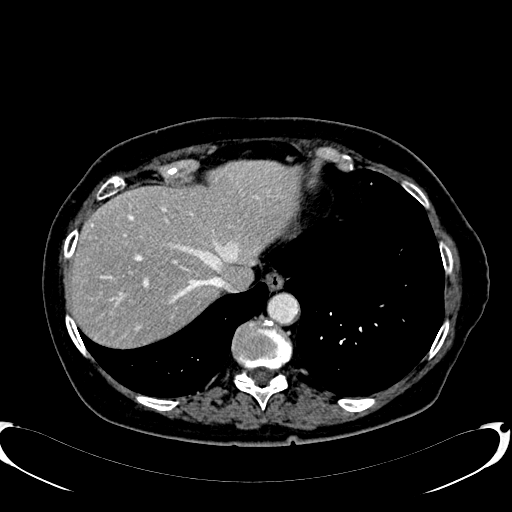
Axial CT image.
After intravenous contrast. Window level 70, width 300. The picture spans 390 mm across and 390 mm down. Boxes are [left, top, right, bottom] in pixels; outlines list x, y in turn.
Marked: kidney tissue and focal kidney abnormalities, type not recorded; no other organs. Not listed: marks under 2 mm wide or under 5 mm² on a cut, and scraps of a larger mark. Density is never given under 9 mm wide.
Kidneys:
The slice lies above the level of the kidney, by roughly 5 cm; no kidney tissue is cut.